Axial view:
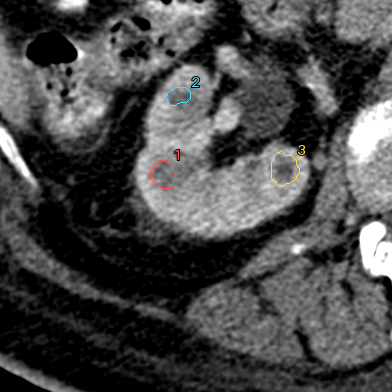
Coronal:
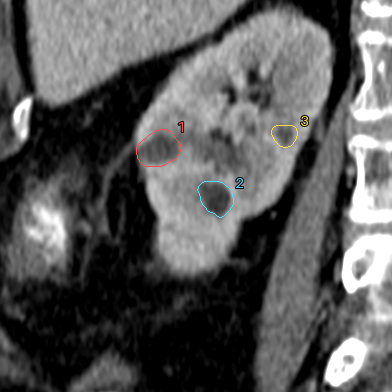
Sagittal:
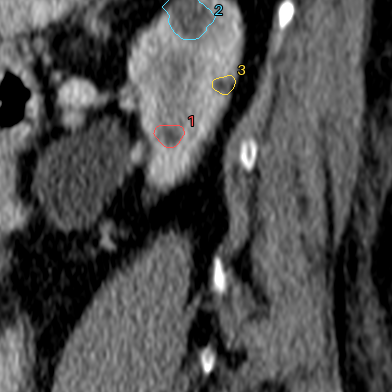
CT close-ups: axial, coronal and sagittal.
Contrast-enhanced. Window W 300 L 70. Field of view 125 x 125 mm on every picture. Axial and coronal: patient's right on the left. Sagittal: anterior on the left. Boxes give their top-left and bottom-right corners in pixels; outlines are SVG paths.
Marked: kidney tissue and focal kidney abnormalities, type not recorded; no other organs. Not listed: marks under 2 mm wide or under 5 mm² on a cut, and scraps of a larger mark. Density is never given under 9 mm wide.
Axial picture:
Right kidney tissue: outline M186 66H198L210 86V109L207 115L212 125V134L210 136V145L205 153V156L208 159L212 162H222L224 164L248 162L273 147H290L305 157L308 163V179L303 191L267 225H262L247 232H239L234 235H193L188 230L170 225L162 217L155 215L149 209L147 202L139 194L137 187V167L139 165V155L144 145V128L147 124V117L157 97V92L168 79Z; the slice crosses its middle third.
1. Focal abnormality of the right kidney, lateral part, 8 x 7 mm.
2. 7 x 4 mm focal abnormality of the right kidney, anterior part.
3. Focal abnormality of the right kidney, medial part, 10 x 8 mm.
Marked but not outlined on the picture:
Focal abnormality of the right kidney, outline M135 187L139 188V193L146 200L147 206L166 227L167 236L163 240H153L151 242L145 240L142 237L139 231V217L129 204V198Z; seen only at its margin on this cut.
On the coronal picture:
Right kidney tissue: outline M267 9H277L288 13L300 10L308 18L315 20L328 35L332 65L330 87L318 121L306 137L291 165L276 202L260 220L247 221L240 228L241 238L231 247L223 266L208 276H194L189 280L176 275L167 268L156 247L152 219V202L140 169L141 163L164 164L168 160L173 159L179 150V146L170 133L157 132L137 147L135 142L140 123L159 92L179 66L194 53L204 47L212 45L219 38L224 37L231 29L236 28L246 19H250Z.
1. 13 x 11 mm focal abnormality of the right kidney, lateral middle third.
2. The right kidney has a focal abnormality of 12 x 9 mm.
3. Focal abnormality of the right kidney, medial part, 7 x 7 mm.
Marked but not outlined on the picture:
Focal abnormality of the right kidney, at x1=273 y1=0 x2=294 y2=15; only its edge is cut here.
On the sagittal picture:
Right kidney tissue: outline M197 0H232L235 2L241 21V55L236 73L214 82V87L224 93L226 97L223 115L203 144L197 160L180 178L168 182L161 178L154 170L149 148V138L139 119L135 88L127 83V63L131 59L132 48L139 35L155 23L164 10L171 15L170 22L173 28L182 37H198L204 31L206 25L212 21L214 17Z.
1. Focal abnormality of the right kidney, 9 x 6 mm.
2. Right renal focal abnormality, partly outside the picture.
3. 7 x 5 mm focal abnormality of the right kidney, posterior part.
Axial x1=271 y1=150 x2=300 y2=187, coronal x1=271 y1=125 x2=298 y2=148 and sagittal x1=153 y1=125 x2=185 y2=148 show the same focal abnormality: right kidney, medial part, at the junction of the middle third and upper third, transverse 8 mm, AP 11 mm, craniocaudal 6 mm.